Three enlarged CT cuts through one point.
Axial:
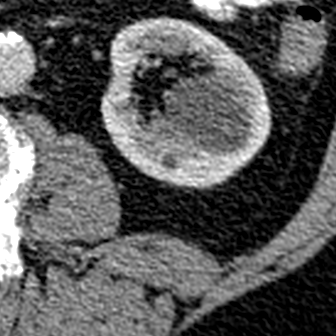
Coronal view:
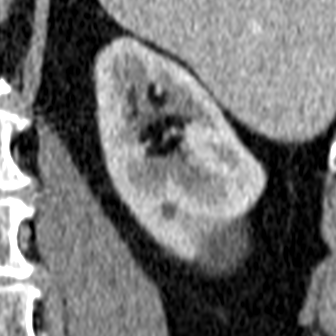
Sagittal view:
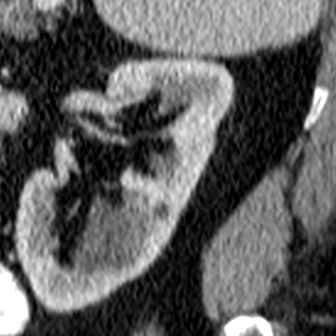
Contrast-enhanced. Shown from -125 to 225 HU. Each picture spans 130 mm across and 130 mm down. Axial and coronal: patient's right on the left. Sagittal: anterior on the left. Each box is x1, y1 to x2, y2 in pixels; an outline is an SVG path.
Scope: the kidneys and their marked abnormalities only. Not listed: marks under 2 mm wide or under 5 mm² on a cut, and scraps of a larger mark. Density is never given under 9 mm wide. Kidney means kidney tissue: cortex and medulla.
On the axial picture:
Left kidney tissue: outline M143 19H179L181 21H186L203 31H206L218 41H223L237 55L243 58L244 62L260 80L263 90L268 93L270 114L273 118V130L270 135V139L268 143L261 148L256 158L235 176L230 178L226 183H218L208 188H190L188 186H180L175 183H165L163 181H159L143 173L127 159L123 158L116 146L111 141L106 131V126L103 121V113L101 111V103L103 101L104 95L113 79V69L111 67V44L116 34L121 29L127 28Z.
- 9 x 7 mm abnormality of the left kidney, posterior part, at x1=158 y1=149 x2=181 y2=173.
- The left kidney has an abnormality of 37 x 29 mm, lateral part, at x1=163 y1=71 x2=253 y2=153; mean about 15 HU, lower than the kidney tissue beside it (about 110 HU).
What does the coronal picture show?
Left kidney tissue: outline M120 34H129L137 41L142 42L161 56L167 57L181 65L191 75L204 99L217 111L223 113L238 135L239 140L257 160L266 174V182L262 193L246 220L223 223L215 218H211L207 222L202 234L199 254L194 264L187 263L171 253L158 243L142 226L135 215L118 196L111 183L105 165L97 120V91L95 86L94 70L96 60L101 51L109 42Z.
The left kidney has an abnormality of 7 x 7 mm, at x1=158 y1=199 x2=180 y2=218.
The left kidney has an abnormality of 23 x 21 mm, lateral lower pole, at x1=194 y1=216 x2=250 y2=272.
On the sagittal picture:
Left kidney tissue: outline M150 58H163L176 61H205L208 63L221 65L229 74L232 81V99L229 110L217 131L215 137V147L204 173L198 179L190 197L186 202L185 208L177 221L169 242L158 258L142 271L122 283L96 305L89 306L80 313H50L41 304L29 282L28 276L21 261L19 250L16 245V214L19 209L24 190L32 178L42 170H48L53 175V221L51 232L53 236V245L59 259L62 262L75 263L92 275H100L107 271H125L128 269L134 257L138 238L115 206L118 202L127 199L124 176L129 170L141 174L148 173L158 159L164 157L168 153L172 147L171 130L178 115L179 110L177 108L165 109L163 94L158 89H155L144 96H112L109 94V88L112 75L120 66L132 61L146 60Z.
- The left kidney has an abnormality of 29 x 26 mm, lower pole, at x1=72 y1=200 x2=140 y2=277.
- 7 x 6 mm abnormality of the left kidney, posterior mid portion, at x1=150 y1=199 x2=172 y2=219.
Axial x1=158 y1=149 x2=181 y2=173, coronal x1=158 y1=199 x2=180 y2=218 and sagittal x1=150 y1=199 x2=172 y2=219 show the same abnormality: left kidney, posterior mid portion, transverse 7 mm, AP 8 mm, craniocaudal 6 mm.